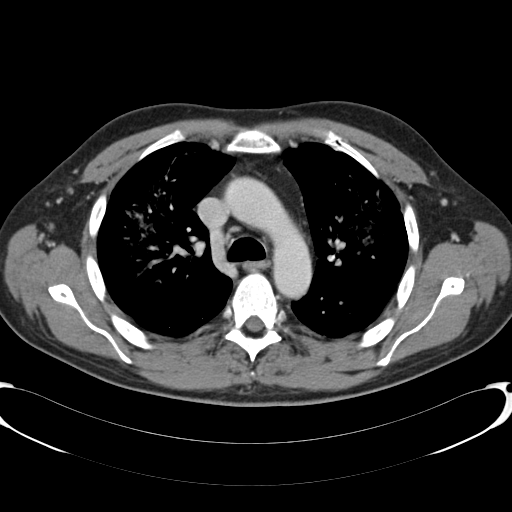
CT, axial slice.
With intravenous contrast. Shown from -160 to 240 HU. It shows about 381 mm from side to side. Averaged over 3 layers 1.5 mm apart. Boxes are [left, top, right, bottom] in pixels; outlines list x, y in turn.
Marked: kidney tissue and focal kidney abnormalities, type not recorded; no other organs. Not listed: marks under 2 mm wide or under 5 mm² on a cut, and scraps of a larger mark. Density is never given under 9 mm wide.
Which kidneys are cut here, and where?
The slice lies above the level of the kidneys, by roughly 16 cm; no kidney tissue is cut.
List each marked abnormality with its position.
None.